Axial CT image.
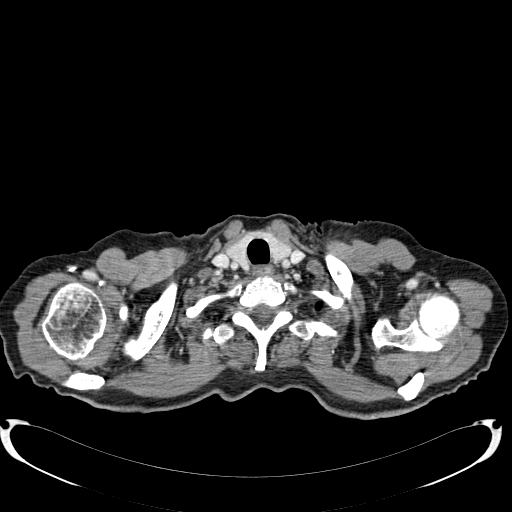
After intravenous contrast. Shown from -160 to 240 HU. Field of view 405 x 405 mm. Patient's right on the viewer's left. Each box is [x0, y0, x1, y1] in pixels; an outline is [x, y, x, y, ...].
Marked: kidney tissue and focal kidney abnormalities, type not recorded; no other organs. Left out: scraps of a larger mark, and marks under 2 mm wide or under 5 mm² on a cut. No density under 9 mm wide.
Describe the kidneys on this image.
The slice lies above the level of the kidney, by about 29 cm; no kidney tissue is cut.